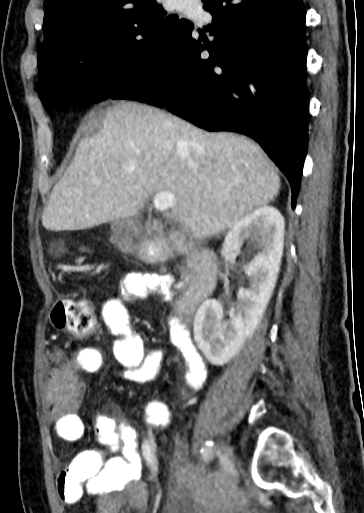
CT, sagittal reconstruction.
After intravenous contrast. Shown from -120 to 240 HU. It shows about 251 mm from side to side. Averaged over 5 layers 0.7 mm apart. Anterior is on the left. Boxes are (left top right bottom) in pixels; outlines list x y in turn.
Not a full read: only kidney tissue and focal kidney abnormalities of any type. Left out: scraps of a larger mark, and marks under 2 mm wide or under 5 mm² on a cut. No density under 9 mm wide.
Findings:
The right renal parenchyma is at (192 205 286 368).
No lesion is recorded in the right kidney on this cut.